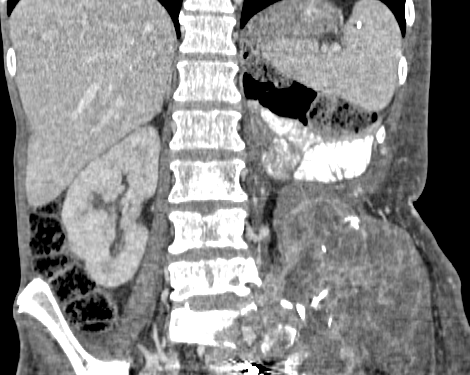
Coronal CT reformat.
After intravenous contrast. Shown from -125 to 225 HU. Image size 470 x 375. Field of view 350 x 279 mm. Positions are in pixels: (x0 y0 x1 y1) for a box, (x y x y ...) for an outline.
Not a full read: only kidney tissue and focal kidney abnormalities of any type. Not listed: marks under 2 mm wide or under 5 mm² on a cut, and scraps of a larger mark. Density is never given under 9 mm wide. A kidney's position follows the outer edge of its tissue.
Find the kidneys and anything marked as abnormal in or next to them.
Right kidney (60 125 163 290). There is no left kidney.
The right kidney shows no marked focal abnormality here.